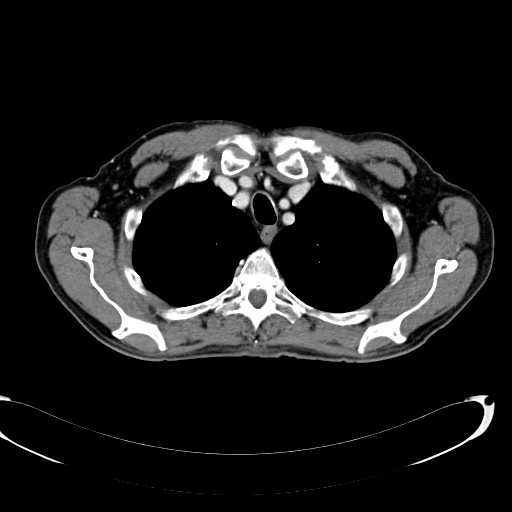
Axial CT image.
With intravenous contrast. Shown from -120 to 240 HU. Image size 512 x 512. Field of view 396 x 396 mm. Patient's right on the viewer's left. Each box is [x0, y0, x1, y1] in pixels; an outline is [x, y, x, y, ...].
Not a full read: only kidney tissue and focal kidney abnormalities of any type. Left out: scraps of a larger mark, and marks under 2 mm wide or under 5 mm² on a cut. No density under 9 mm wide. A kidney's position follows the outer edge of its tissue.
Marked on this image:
The slice lies above the level of the kidney, by about 23 cm; no kidney tissue is cut.